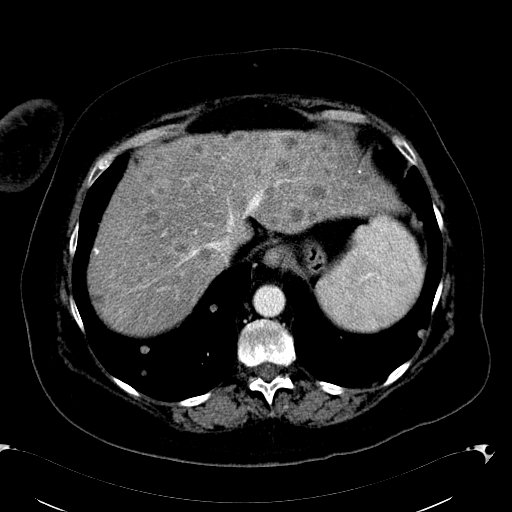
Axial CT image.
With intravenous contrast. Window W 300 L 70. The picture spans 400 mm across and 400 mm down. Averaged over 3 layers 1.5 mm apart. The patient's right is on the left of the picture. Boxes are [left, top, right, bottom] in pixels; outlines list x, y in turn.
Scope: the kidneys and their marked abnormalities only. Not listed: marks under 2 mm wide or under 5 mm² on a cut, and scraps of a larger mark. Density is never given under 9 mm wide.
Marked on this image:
The slice lies above the level of the kidneys, by less than 3 cm; no kidney tissue is cut.